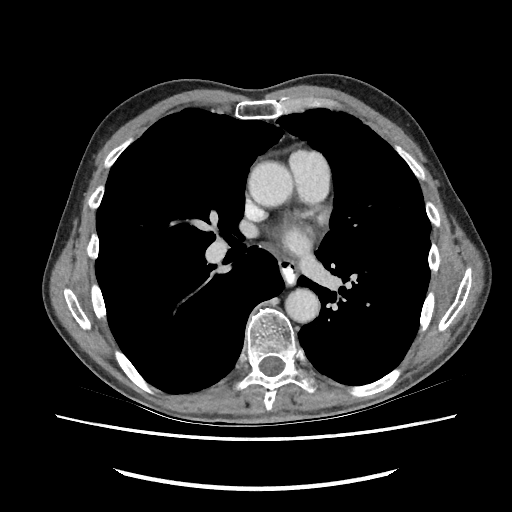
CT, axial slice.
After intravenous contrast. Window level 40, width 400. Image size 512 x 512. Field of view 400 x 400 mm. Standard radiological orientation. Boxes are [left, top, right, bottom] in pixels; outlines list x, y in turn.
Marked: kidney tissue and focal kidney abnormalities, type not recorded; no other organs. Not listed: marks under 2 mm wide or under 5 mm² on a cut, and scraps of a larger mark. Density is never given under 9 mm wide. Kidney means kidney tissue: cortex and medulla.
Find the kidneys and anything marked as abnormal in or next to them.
The slice lies above the level of the kidneys, by roughly 12 cm; no kidney tissue is cut.